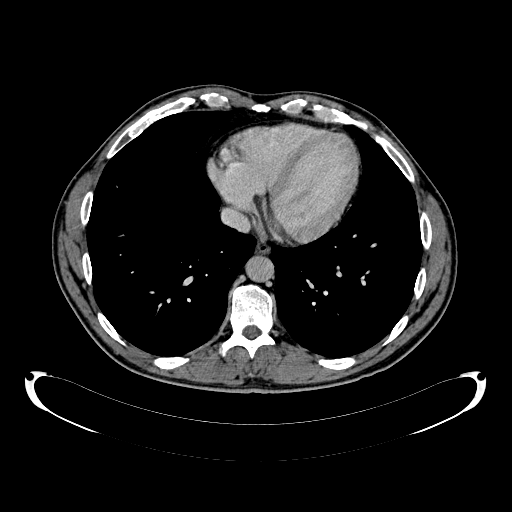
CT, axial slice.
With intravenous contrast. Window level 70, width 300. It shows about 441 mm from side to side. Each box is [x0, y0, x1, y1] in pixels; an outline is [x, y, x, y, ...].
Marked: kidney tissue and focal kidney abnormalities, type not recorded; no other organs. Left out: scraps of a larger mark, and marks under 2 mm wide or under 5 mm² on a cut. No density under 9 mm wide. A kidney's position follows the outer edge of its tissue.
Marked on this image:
No kidney is on this slice, which lies roughly 8 cm above the level of the kidneys.